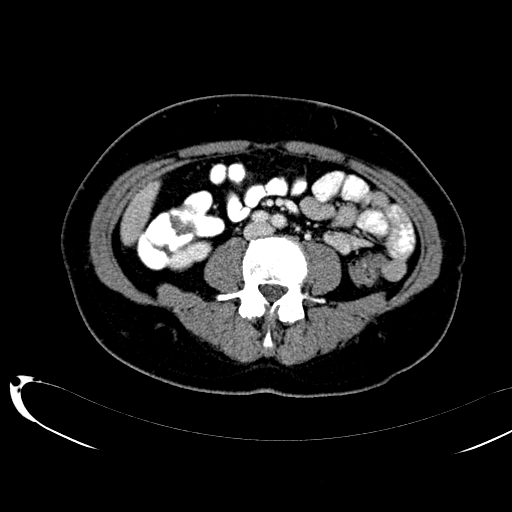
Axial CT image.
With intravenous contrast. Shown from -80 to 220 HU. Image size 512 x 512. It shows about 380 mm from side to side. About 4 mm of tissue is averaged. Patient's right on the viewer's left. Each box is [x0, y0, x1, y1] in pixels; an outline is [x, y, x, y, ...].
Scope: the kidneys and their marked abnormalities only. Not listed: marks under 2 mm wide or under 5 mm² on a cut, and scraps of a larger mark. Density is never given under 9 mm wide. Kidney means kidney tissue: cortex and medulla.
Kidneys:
Right kidney tissue: [167, 241, 212, 271], cut through its lower pole. The left kidney is not seen on this cut.
No focal abnormality is marked in the right kidney on this image.